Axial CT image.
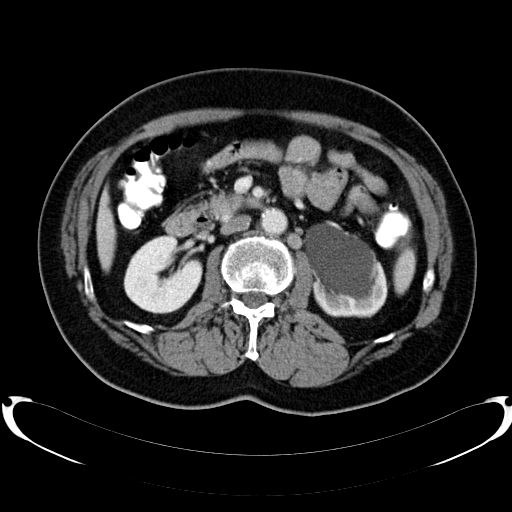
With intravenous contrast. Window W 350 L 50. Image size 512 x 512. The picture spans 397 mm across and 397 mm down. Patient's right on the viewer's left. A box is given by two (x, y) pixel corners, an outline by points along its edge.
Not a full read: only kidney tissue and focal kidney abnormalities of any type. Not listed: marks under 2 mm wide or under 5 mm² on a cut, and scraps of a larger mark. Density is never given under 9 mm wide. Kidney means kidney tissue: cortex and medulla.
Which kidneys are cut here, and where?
Right kidney (122, 234)-(204, 315); the slice crosses its middle third. Left kidney (312, 260)-(390, 319), at the level of its middle third.
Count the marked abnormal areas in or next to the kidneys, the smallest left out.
None.
No focal abnormality is marked in either kidney on this image.